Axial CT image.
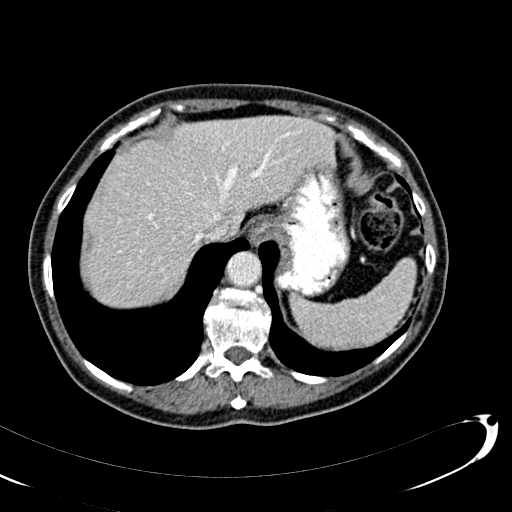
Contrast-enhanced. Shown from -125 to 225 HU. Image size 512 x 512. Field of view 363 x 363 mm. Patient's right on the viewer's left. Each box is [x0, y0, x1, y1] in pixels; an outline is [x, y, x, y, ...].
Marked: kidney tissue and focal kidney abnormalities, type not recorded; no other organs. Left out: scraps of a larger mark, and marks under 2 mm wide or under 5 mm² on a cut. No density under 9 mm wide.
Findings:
The slice lies above the level of the kidneys, by roughly 3 cm; no kidney tissue is cut.